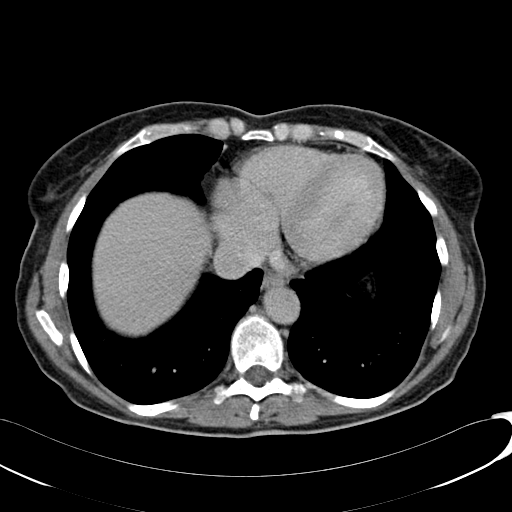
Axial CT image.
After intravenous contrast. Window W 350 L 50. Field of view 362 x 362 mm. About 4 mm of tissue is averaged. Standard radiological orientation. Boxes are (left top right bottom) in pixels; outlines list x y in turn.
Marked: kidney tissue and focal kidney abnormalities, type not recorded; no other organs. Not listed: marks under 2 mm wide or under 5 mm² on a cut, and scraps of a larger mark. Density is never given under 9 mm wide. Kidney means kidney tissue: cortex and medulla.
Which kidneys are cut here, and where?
This slice is about 4 cm above the level of the kidneys and shows no kidney.
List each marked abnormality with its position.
None.